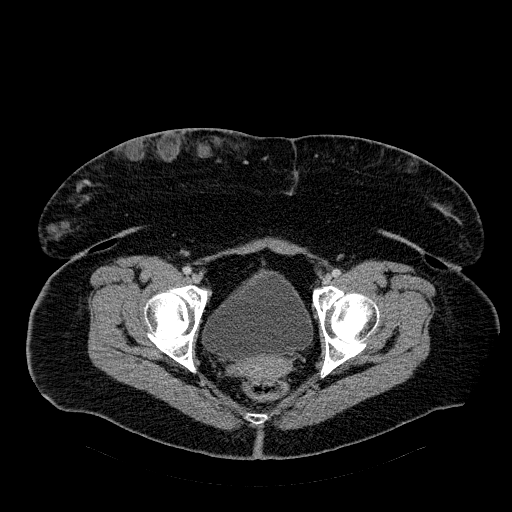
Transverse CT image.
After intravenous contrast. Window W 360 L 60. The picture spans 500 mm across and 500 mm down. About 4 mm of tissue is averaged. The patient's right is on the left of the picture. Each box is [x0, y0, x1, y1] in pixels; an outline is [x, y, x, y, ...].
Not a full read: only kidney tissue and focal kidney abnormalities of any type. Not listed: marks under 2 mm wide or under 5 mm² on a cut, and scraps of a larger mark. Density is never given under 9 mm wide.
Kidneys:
The slice lies below the level of the kidneys, by roughly 20 cm; no kidney tissue is cut.